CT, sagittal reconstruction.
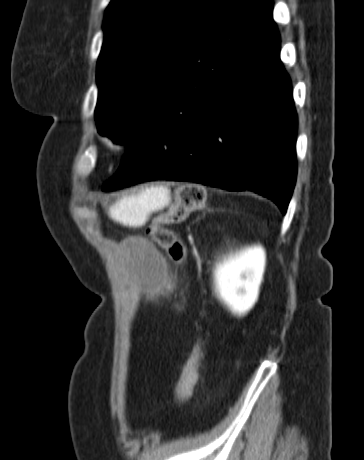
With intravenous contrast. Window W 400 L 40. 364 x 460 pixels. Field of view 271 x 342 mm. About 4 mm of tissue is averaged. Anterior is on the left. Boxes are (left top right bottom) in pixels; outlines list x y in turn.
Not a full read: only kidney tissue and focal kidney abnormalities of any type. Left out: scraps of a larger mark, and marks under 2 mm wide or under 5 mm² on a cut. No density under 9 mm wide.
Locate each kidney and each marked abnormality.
Left kidney tissue: outline (251 246 261 246 265 252 265 268 263 278 258 293 258 297 254 305 247 312 237 313 231 310 220 298 218 290 216 288 215 271 219 264 221 264 222 262 244 248 248 248).
No abnormality is recorded in the left kidney on this cut.